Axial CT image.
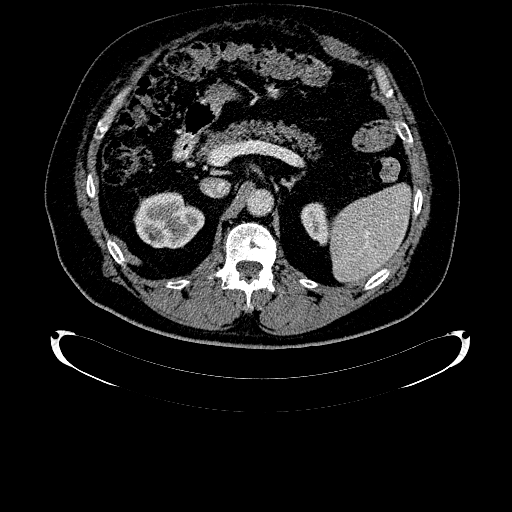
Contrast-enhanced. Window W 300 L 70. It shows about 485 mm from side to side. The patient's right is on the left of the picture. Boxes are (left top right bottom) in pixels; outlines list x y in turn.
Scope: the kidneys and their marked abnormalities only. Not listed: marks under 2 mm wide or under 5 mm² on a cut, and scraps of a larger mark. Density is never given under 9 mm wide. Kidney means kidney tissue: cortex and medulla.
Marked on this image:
Right kidney tissue: (132 190 207 250), at the level of its upper pole. The left renal parenchyma is at (299 201 329 247), at the level of its upper pole.
9 x 7 mm focal lesion of the right kidney, posterolateral part, at (147 231 157 242).
The left kidney shows no marked focal lesion here.